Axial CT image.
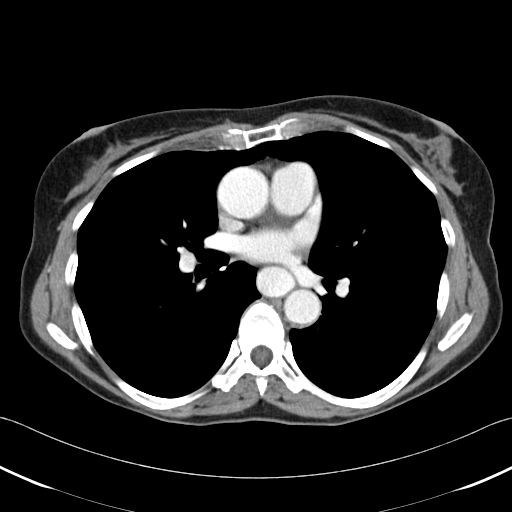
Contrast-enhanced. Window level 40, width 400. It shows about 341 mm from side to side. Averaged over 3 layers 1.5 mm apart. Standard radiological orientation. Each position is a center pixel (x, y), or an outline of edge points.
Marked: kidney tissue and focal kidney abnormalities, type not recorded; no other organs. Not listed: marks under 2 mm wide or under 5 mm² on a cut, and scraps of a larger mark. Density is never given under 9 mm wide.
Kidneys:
The slice lies above the level of the kidneys, by roughly 10 cm; no kidney tissue is cut.